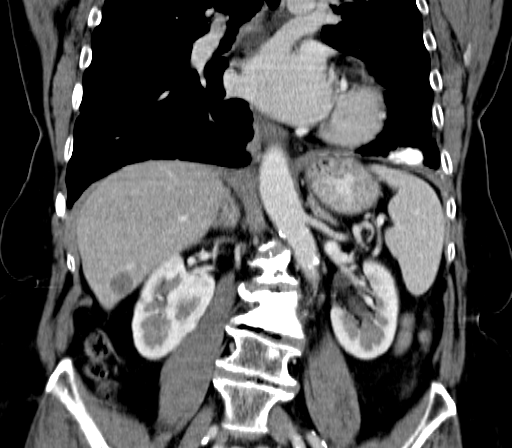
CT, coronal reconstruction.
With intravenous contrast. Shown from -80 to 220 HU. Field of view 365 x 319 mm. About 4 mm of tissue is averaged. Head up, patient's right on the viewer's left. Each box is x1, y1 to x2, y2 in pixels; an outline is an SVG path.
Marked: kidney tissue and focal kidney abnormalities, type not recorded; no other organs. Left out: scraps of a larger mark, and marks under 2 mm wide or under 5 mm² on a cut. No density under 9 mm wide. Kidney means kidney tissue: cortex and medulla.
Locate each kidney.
The right renal parenchyma is at x1=130 y1=252 x2=217 y2=362. Left kidney tissue: x1=328 y1=259 x2=400 y2=362.
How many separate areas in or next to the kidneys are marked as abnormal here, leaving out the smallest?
None to list on this cut.
No focal abnormality is marked in the left kidney on this image.